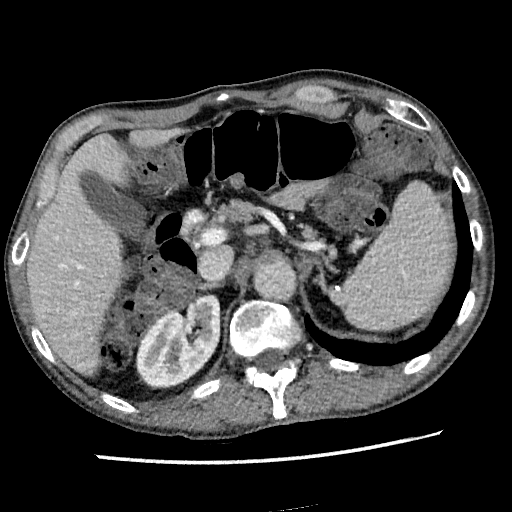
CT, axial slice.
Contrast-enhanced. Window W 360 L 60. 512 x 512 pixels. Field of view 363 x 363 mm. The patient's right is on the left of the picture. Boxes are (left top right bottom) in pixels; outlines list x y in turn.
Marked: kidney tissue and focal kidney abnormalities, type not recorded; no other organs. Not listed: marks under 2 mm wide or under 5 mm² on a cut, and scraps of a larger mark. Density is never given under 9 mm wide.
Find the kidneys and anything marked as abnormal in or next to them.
The right renal parenchyma is at (135 293 222 390); the slice crosses its middle third. The left kidney is not seen on this cut.
The right kidney shows no marked focal lesion here.